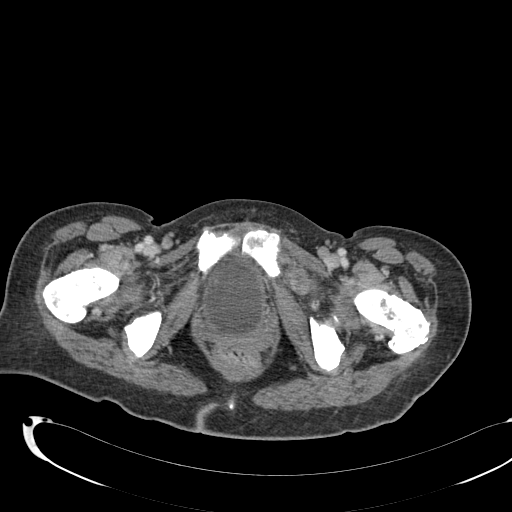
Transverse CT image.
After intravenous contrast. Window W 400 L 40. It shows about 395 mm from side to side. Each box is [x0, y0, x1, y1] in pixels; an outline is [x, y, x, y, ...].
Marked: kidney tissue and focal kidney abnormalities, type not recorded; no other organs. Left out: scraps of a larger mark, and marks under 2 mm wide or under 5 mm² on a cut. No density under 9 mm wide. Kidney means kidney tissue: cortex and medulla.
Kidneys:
This slice is about 16 cm below the level of the kidneys and shows no kidney.